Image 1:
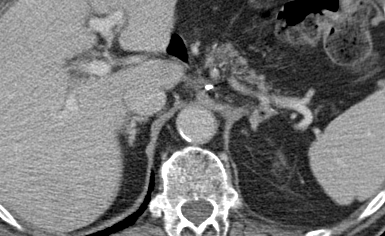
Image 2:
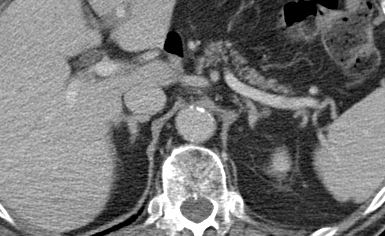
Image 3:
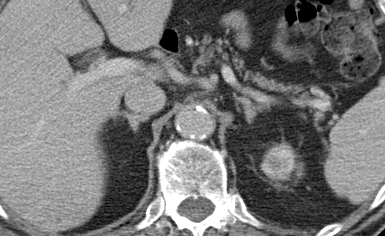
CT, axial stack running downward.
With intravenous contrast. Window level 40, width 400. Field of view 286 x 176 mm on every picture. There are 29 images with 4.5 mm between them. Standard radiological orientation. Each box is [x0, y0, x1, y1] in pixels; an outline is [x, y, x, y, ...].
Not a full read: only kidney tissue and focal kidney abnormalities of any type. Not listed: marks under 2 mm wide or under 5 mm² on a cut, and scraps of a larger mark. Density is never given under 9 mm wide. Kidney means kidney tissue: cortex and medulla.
The left kidney comes into view on image 2. On image 2, left kidney [268, 148, 293, 176]. No focal lesion is marked on images 1 to 3.
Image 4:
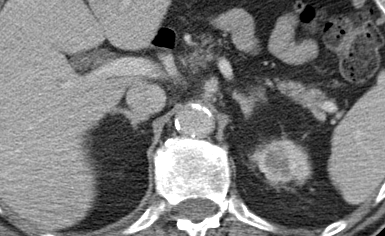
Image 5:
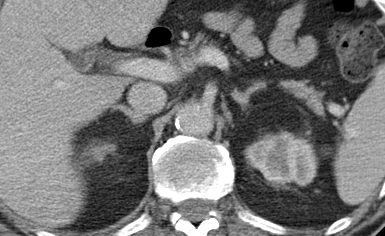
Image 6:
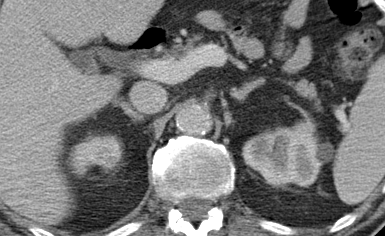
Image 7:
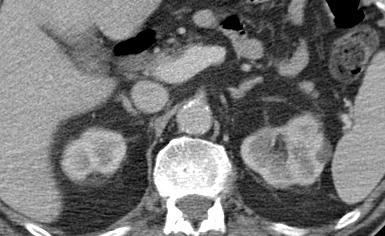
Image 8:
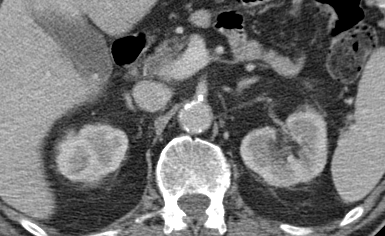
Right kidney: first seen on image 5. On image 7, right kidney [58, 126, 129, 184] and left kidney outline [307, 115, 314, 116, 318, 120, 321, 125, 323, 139, 327, 144, 319, 150, 317, 154, 317, 158, 322, 163, 328, 160, 329, 162, 323, 167, 319, 176, 310, 185, 292, 184, 289, 186, 271, 186, 259, 174, 245, 164, 242, 158, 241, 149, 243, 142, 248, 137, 257, 132, 268, 130, 268, 128, 282, 128, 293, 119, 299, 116]. The left kidney has a focal lesion of 14 by 11 mm, lateral upper pole, on images 5 to 7, widest on image 6 at [316, 142, 333, 162]; mean about 15 HU, close to water in density.
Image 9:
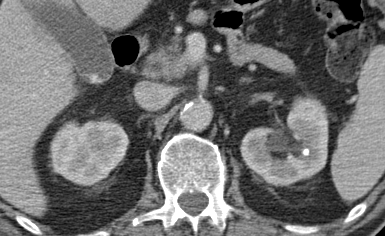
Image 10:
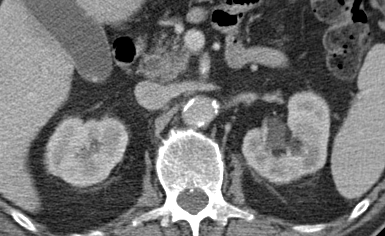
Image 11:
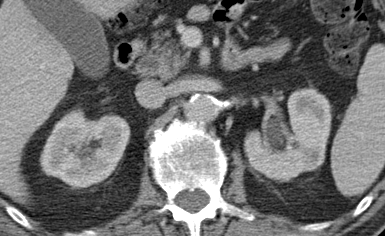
On image 9, right kidney [49, 119, 130, 187] and left kidney [239, 96, 330, 187].
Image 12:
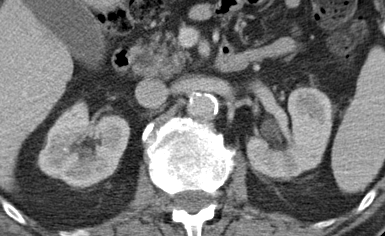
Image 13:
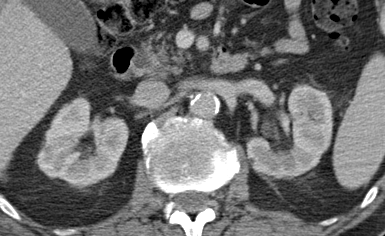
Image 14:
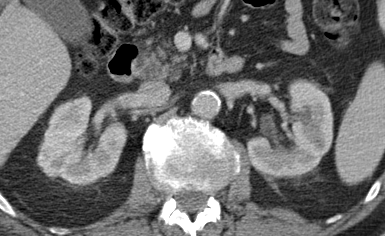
On image 13, right kidney [35, 96, 130, 191] and left kidney [245, 83, 336, 180]. Focal lesion of the left kidney, medial part, at the junction of the mid portion and upper pole, 7 by 6 mm, seen from image 12 to 13; on image 12 it is at [243, 135, 251, 143]. 5 by 4 mm focal lesion of the left kidney, posteromedial part, at the junction of the mid portion and upper pole, on image 13 at [248, 157, 256, 166].
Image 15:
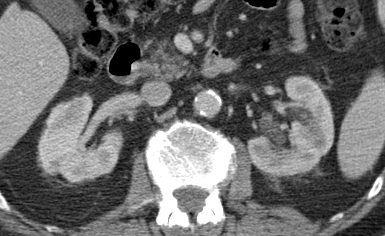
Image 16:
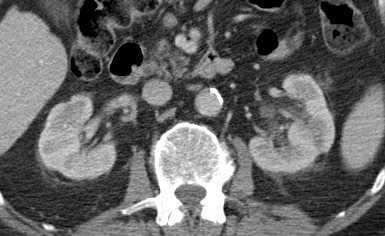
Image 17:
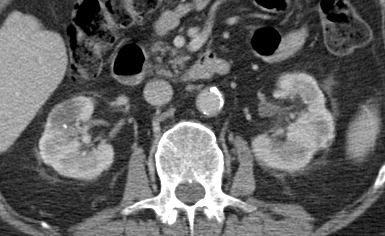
Image 17: right kidney outline [74, 96, 91, 97, 94, 100, 94, 112, 92, 116, 88, 120, 84, 121, 80, 127, 80, 147, 83, 149, 92, 149, 104, 143, 112, 145, 114, 150, 114, 159, 111, 166, 97, 177, 91, 179, 78, 179, 62, 176, 52, 167, 45, 165, 39, 152, 39, 143, 43, 133, 43, 129, 46, 126, 46, 121, 49, 114, 57, 104, 61, 105, 54, 114, 55, 119, 59, 121, 62, 125, 66, 123, 68, 125, 71, 124, 68, 121, 71, 119, 75, 111, 75, 109, 70, 99] and left kidney [250, 71, 337, 173]. The right kidney shows a focal lesion that goes on past image 17. The left kidney shows a focal lesion that goes on past image 17.
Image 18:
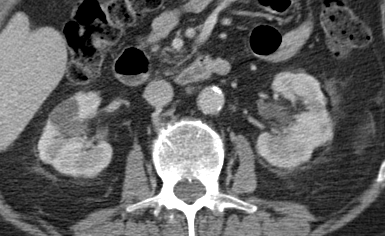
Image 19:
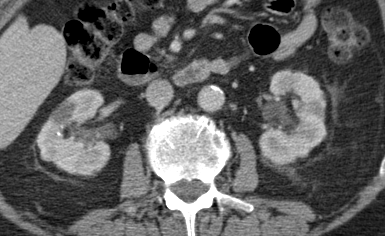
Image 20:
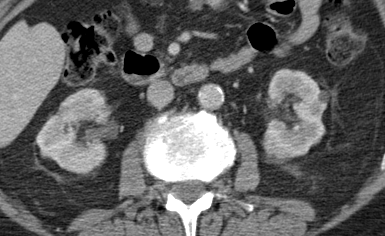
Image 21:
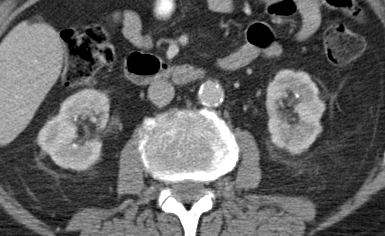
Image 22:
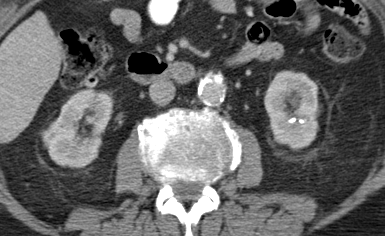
Image 19: right kidney outline [85, 90, 94, 90, 99, 92, 102, 95, 104, 103, 97, 110, 96, 116, 86, 118, 85, 118, 87, 119, 80, 124, 77, 128, 76, 138, 84, 145, 91, 144, 96, 141, 103, 141, 107, 143, 110, 147, 110, 156, 106, 166, 93, 176, 69, 174, 62, 171, 54, 163, 43, 160, 41, 158, 41, 153, 37, 140, 42, 127, 50, 118, 58, 123, 66, 123, 69, 121, 73, 114, 74, 107, 73, 102, 67, 100, 74, 93] and left kidney [257, 69, 331, 166]. The left kidney has a focal lesion of 6 by 5 mm, posterolateral mid portion, seen from image 17 to 18; on image 18 it is at [325, 139, 334, 147]. 24 by 18 mm focal lesion of the right kidney, anterior part, at the junction of the lower pole and mid portion, seen from image 17 to 19; on image 18 it is at [49, 97, 80, 127]; about 20 HU inside, darker than the nearby kidney tissue (about 95 HU). 8 by 8 mm focal lesion of the left kidney, anterolateral lower pole, on images 19 to 21, widest on image 20 at [317, 91, 330, 103].
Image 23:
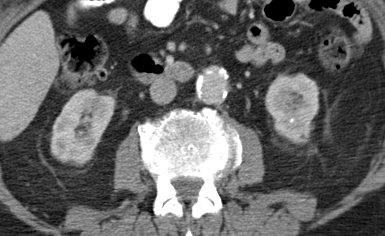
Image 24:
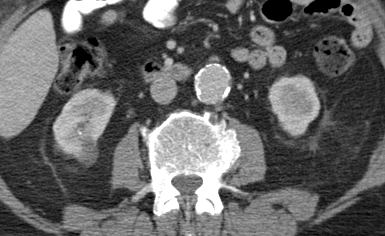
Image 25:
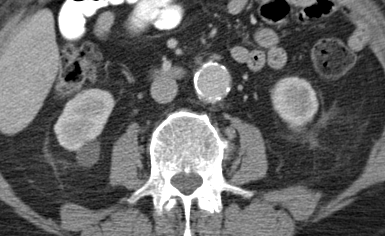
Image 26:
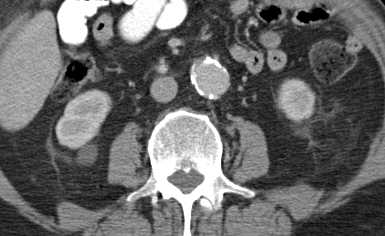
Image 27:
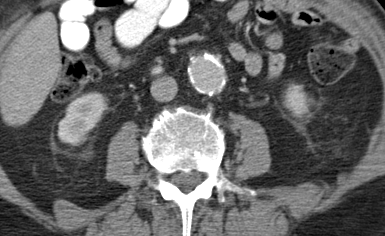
Image 23: right kidney [48, 87, 117, 166] and left kidney [263, 72, 321, 146]. The left kidney has a focal lesion of 7 by 5 mm, posterior lower pole, seen on image 23, [299, 134, 307, 141]. 22 by 15 mm focal lesion of the right kidney, posterior lower pole, on images 24 to 27, widest on image 25 at [75, 140, 100, 168]; average density 20 HU, near water density. Left kidney: last seen on image 27.
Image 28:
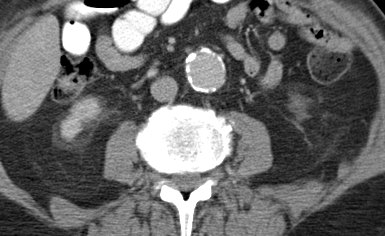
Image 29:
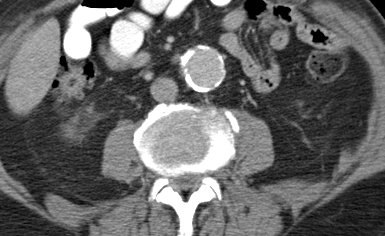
On image 28, right kidney [59, 96, 101, 141]. Right kidney: last seen on image 28.
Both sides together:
Right kidney: about 11.5 cm long, about 190 mL of kidney tissue, two marked focal lesions.
Left kidney: about 13 cm long, about 210 mL of kidney tissue, six marked focal lesions.